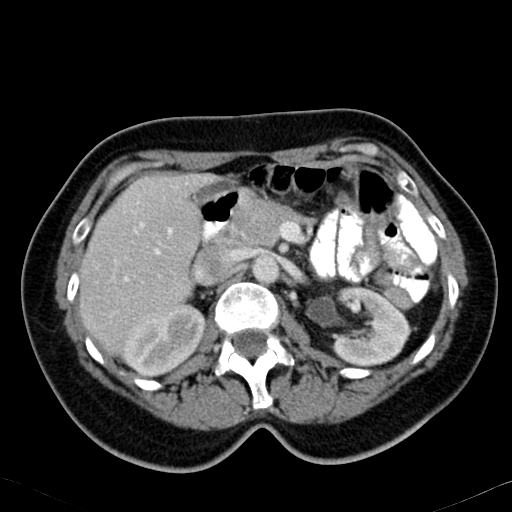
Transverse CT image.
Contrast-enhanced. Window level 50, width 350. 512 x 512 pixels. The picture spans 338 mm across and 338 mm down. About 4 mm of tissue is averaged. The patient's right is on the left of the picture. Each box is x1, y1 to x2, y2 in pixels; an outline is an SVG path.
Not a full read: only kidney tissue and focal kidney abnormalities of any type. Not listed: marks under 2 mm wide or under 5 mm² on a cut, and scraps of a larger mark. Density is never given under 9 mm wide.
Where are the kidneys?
Right kidney tissue: outline M184 305H188L199 310L205 319V329L202 338L192 355L178 367L162 375L157 376H144L137 370L129 366L124 359V347L127 339L135 327L150 316H168L179 306Z; the slice crosses its upper third. Left kidney tissue: outline M345 288L370 289L390 302L406 318L410 327L409 338L398 356L380 365L358 366L353 365L339 358L334 352L332 346L339 338H348L349 340H367V339H354L363 338L369 336L372 333L375 322L374 318L366 310V308L361 302L341 299L340 292Z, at the level of its middle third.
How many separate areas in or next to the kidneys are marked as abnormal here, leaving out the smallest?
None.
No focal abnormality is marked in either kidney on this image.